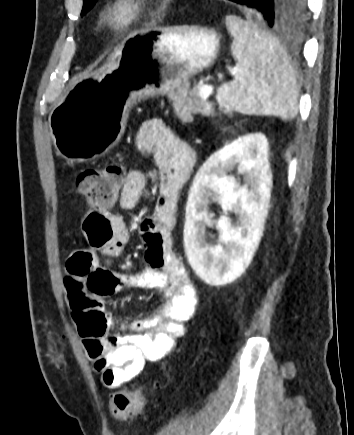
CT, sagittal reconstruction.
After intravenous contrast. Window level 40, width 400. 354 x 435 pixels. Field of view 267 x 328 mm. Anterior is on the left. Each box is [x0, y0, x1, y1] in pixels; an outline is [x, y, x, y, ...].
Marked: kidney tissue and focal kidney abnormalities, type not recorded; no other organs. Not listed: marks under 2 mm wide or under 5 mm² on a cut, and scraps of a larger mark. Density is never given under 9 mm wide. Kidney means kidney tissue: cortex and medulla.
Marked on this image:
Left kidney [181, 131, 275, 289].
The left kidney shows no marked abnormality here.